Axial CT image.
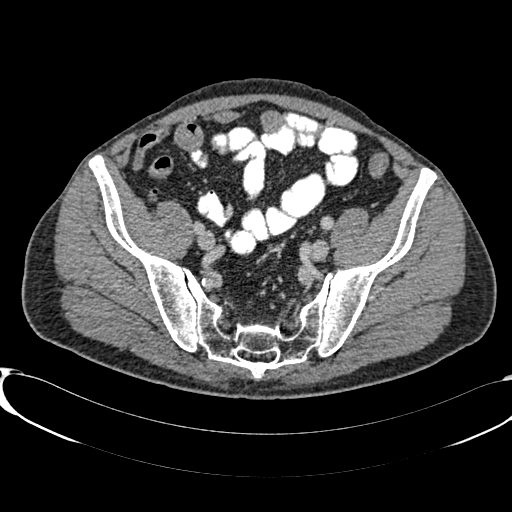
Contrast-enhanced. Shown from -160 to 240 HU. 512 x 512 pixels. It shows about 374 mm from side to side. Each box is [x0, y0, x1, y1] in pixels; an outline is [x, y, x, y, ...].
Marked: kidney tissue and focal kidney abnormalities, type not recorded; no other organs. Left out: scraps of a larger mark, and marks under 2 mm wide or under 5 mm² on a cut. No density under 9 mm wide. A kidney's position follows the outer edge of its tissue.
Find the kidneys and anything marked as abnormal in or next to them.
No kidney is on this slice, which lies about 11 cm below the level of the kidneys.